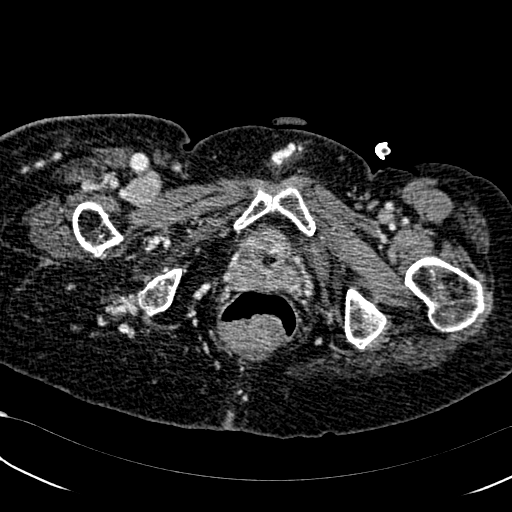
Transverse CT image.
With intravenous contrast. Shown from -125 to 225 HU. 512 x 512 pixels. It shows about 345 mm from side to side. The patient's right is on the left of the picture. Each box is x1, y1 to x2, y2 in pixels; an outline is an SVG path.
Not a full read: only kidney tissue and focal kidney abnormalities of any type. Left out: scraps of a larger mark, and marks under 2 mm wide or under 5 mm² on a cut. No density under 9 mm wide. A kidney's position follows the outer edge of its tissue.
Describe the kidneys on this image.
The slice lies below the level of the kidney, by roughly 21 cm; no kidney tissue is cut.